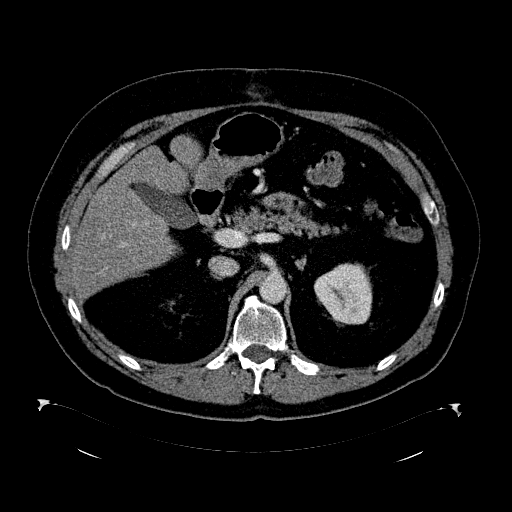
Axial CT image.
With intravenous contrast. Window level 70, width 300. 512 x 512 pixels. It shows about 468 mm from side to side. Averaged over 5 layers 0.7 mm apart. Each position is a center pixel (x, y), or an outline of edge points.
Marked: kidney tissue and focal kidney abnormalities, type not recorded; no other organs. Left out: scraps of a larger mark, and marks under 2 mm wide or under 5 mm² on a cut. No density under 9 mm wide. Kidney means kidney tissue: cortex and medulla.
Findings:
The right kidney ends at about this level. Left kidney tissue: outline (340, 264) (357, 264) (363, 267) (367, 272) (372, 295) (372, 307) (369, 318) (361, 325) (347, 324) (336, 321) (328, 313) (325, 306) (319, 300) (315, 292) (315, 281) (320, 276) (331, 270) (333, 267); the slice crosses its upper pole.
The left kidney shows no marked focal abnormality here.